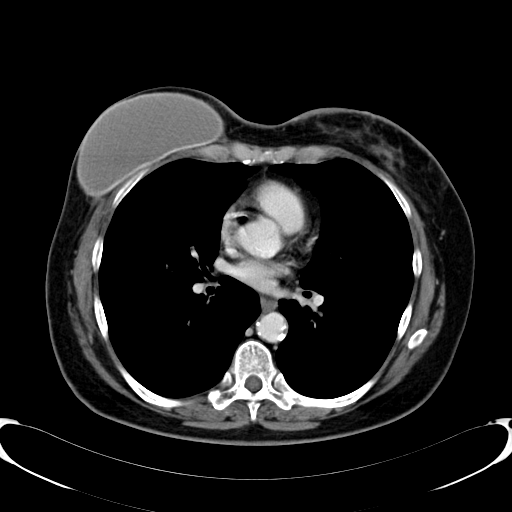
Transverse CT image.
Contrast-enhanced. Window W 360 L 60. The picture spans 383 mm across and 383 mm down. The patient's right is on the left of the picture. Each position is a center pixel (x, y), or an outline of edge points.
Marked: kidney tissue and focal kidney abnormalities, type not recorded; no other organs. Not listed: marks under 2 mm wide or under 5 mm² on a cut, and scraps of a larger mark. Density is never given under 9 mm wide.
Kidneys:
This slice is roughly 12 cm above the level of the kidneys and shows no kidney.